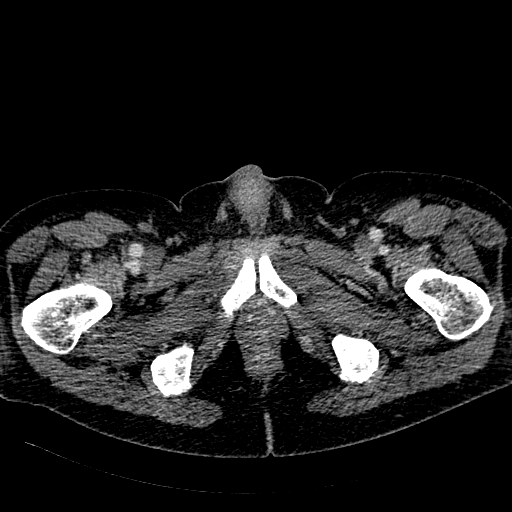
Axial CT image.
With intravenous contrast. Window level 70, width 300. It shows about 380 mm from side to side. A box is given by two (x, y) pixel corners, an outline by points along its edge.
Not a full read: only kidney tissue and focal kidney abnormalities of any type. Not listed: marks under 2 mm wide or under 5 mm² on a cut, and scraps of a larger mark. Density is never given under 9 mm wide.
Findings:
This slice is about 21 cm below the level of the kidneys and shows no kidney.